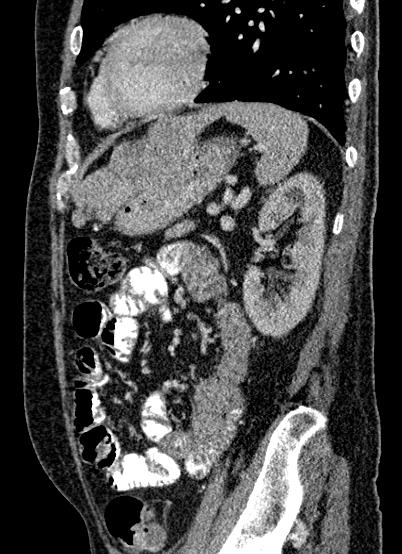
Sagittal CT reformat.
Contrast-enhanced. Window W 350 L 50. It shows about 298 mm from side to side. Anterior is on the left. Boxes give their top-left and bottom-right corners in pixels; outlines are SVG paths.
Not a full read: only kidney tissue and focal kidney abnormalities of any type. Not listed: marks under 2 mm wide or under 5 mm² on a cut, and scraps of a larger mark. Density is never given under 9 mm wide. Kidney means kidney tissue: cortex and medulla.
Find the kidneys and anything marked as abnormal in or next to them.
The left renal parenchyma is at x1=241 y1=171 x2=328 y2=339.
[{"finding": "abnormality", "kidney": "left", "site": "upper pole", "size": "16 x 13 mm", "density": "attenuation near 10 HU, close to water in density", "location": "x1=284 y1=186 x2=306 y2=208"}]